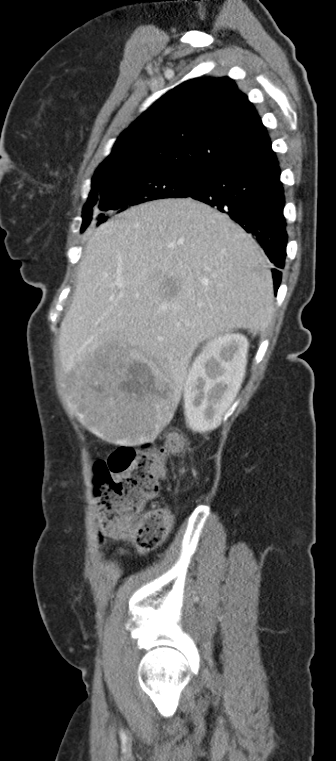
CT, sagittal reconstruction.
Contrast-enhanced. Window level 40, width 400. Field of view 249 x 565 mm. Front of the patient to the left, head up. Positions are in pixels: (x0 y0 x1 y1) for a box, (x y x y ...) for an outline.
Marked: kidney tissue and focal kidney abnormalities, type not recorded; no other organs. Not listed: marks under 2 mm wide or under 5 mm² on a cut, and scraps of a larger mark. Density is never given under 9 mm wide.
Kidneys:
Right kidney (182 331 250 434).